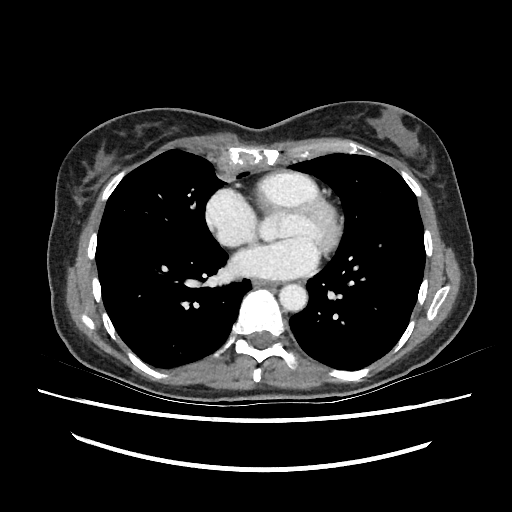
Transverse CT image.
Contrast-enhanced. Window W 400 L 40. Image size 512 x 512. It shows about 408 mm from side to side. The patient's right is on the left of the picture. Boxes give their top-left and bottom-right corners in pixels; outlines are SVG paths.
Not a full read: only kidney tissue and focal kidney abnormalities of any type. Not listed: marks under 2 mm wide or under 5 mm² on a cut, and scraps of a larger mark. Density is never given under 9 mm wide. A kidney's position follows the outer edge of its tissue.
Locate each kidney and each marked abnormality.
This slice is about 9 cm above the level of the kidneys and shows no kidney.